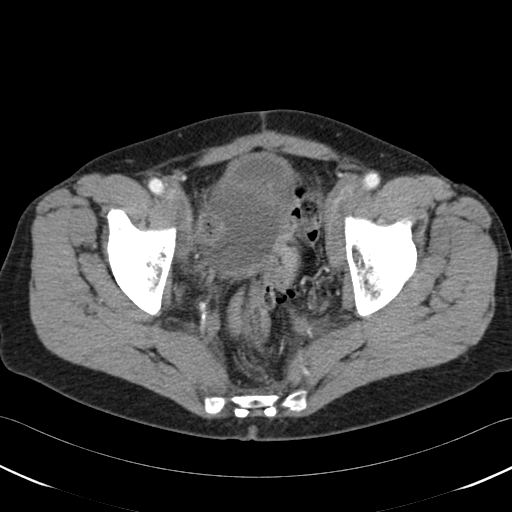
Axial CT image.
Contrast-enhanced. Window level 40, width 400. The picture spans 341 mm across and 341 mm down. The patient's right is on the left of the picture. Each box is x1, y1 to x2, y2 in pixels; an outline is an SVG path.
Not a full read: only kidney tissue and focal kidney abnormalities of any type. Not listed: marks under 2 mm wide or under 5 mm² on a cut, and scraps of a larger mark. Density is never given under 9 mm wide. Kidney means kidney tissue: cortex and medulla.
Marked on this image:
No kidney is on this slice, which lies about 15 cm below the level of the kidneys.